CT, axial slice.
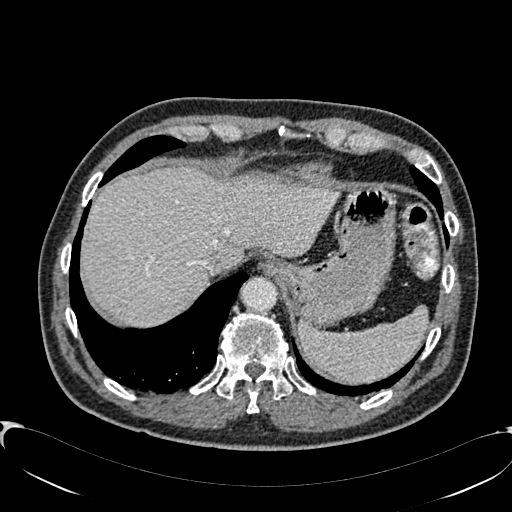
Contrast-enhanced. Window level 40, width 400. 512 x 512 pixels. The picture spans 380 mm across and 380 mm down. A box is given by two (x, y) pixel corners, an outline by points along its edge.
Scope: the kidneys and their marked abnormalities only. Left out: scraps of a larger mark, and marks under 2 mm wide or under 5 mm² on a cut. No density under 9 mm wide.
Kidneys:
The slice lies above the level of the kidney, by roughly 3 cm; no kidney tissue is cut.